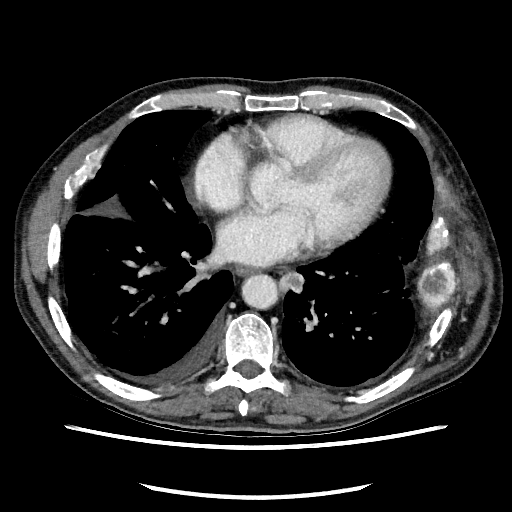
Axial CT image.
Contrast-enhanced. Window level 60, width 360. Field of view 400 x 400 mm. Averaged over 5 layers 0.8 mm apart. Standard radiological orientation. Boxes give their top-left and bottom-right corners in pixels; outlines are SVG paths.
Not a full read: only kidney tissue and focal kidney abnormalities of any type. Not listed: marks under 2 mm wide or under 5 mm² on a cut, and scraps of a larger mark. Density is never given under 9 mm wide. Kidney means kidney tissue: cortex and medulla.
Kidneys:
No kidney is on this slice, which lies roughly 8 cm above the level of the kidneys.